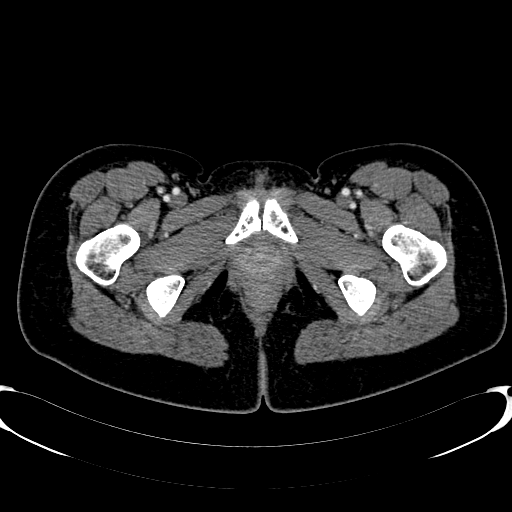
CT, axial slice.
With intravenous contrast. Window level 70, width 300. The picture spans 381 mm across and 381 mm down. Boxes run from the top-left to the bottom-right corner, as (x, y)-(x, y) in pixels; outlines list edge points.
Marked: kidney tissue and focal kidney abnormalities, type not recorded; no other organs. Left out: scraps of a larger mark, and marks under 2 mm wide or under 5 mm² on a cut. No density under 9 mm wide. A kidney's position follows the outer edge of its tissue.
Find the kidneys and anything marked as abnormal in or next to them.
The slice lies below the level of the kidneys, by about 19 cm; no kidney tissue is cut.